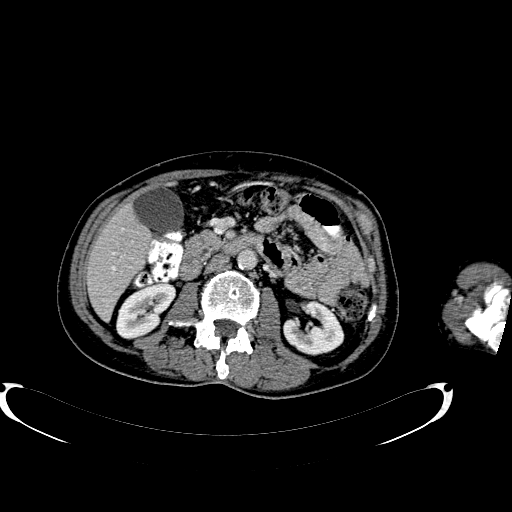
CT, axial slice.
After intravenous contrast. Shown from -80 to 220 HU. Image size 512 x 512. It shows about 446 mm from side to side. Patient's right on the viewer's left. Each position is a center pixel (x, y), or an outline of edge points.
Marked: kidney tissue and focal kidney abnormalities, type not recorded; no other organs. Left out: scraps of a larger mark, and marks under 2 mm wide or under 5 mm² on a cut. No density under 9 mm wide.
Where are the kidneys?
Right kidney tissue: outline (156, 284) (169, 284) (176, 289) (176, 297) (171, 305) (158, 316) (160, 318) (160, 323) (158, 326) (153, 330) (136, 337) (121, 336) (117, 332) (116, 320) (118, 317) (118, 312) (123, 303) (136, 292). Left kidney tissue: outline (310, 301) (322, 303) (334, 312) (344, 332) (344, 340) (340, 346) (330, 352) (317, 356) (305, 354) (297, 350) (288, 342) (284, 332) (284, 324) (288, 320) (294, 320) (298, 328) (301, 331) (303, 330) (307, 335) (310, 333) (310, 329) (318, 328) (321, 326) (320, 322) (316, 318) (313, 318) (313, 316) (310, 314) (305, 314) (300, 307) (301, 302), at the level of its middle third.
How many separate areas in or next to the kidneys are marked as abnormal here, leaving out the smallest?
None.
No abnormality is recorded in either kidney on this cut.